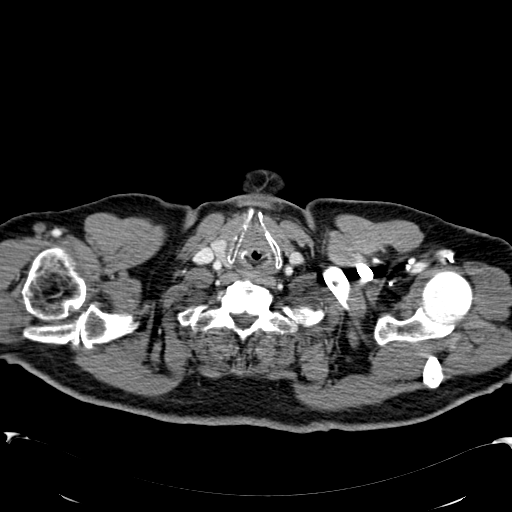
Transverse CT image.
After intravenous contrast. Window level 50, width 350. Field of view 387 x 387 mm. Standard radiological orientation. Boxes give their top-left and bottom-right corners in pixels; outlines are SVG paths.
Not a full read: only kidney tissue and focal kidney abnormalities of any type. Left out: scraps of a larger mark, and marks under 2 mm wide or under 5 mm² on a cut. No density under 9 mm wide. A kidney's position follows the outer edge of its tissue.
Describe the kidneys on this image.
The slice lies above the level of the kidneys, by about 27 cm; no kidney tissue is cut.